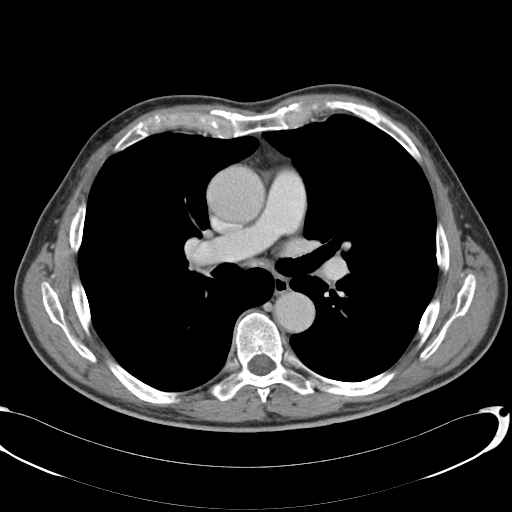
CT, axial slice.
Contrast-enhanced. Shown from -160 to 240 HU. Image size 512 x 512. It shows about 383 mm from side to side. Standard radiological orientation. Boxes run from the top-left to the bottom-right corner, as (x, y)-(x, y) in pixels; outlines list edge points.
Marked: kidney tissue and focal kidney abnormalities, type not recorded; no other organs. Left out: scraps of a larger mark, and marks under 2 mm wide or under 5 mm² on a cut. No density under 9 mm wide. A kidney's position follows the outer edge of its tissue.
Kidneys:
No kidney is on this slice, which lies about 17 cm above the level of the kidneys.